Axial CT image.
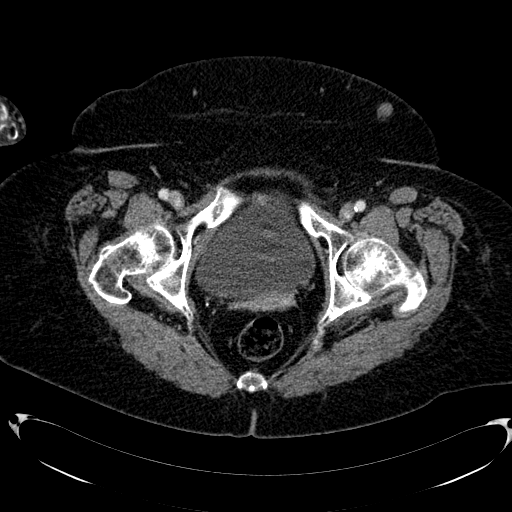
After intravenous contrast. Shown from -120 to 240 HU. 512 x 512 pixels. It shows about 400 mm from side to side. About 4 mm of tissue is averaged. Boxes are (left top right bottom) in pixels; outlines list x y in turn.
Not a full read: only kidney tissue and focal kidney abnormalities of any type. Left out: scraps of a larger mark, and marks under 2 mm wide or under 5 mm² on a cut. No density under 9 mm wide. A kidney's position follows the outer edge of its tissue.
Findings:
This slice is about 14 cm below the level of the kidneys and shows no kidney.